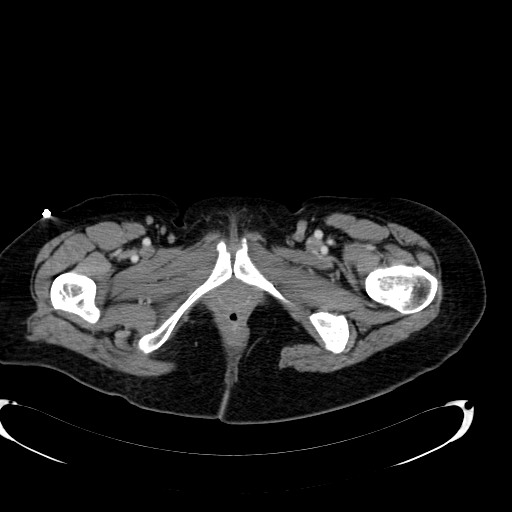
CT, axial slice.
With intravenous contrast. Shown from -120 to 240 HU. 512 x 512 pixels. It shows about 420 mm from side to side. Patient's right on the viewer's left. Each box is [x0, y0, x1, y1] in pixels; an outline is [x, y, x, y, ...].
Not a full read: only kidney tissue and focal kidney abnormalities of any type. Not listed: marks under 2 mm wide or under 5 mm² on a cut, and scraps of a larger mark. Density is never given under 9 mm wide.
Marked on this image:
The slice lies below the level of the kidneys, by about 23 cm; no kidney tissue is cut.